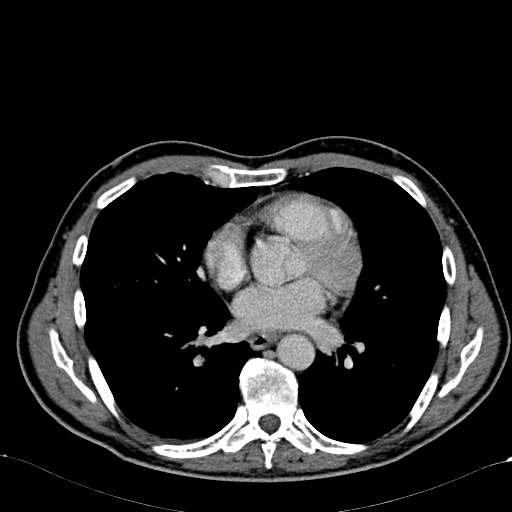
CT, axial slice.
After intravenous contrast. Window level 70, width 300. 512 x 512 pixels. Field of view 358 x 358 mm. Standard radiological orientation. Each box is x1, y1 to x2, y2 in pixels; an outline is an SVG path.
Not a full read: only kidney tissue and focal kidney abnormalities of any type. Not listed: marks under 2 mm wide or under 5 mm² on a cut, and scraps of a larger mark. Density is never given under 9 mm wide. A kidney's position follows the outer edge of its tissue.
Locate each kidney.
The slice lies above the level of the kidney, by about 12 cm; no kidney tissue is cut.
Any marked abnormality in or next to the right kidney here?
No.
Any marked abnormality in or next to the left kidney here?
No.